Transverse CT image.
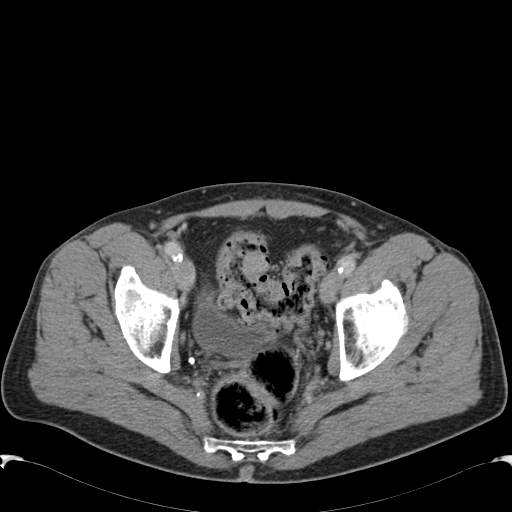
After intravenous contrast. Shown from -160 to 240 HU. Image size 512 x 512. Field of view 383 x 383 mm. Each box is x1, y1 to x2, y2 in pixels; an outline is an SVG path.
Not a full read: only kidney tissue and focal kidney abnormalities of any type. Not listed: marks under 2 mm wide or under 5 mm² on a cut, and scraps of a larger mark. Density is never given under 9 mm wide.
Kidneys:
This slice is roughly 15 cm below the level of the kidneys and shows no kidney.